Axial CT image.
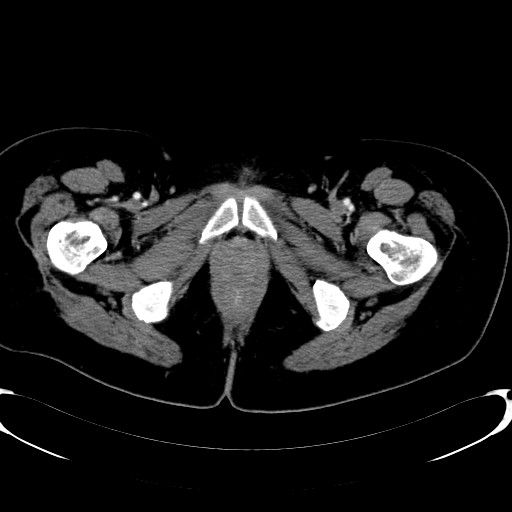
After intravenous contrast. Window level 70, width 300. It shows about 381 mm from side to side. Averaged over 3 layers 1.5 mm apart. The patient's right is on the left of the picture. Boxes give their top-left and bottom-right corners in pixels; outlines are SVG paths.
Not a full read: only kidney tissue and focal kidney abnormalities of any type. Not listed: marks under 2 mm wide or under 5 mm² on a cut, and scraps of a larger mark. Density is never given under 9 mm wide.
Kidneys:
The slice lies below the level of the kidneys, by roughly 20 cm; no kidney tissue is cut.